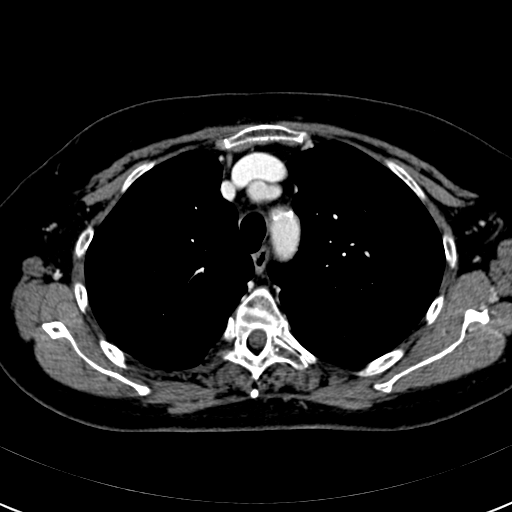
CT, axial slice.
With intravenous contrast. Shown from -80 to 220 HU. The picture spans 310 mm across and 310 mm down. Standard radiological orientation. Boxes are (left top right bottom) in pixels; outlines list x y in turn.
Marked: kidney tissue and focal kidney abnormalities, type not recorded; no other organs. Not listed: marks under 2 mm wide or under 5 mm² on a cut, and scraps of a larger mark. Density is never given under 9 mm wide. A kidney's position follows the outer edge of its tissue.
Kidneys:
This slice is roughly 18 cm above the level of the kidneys and shows no kidney.